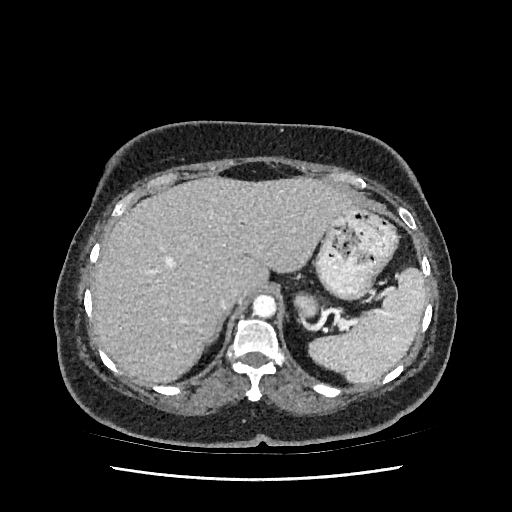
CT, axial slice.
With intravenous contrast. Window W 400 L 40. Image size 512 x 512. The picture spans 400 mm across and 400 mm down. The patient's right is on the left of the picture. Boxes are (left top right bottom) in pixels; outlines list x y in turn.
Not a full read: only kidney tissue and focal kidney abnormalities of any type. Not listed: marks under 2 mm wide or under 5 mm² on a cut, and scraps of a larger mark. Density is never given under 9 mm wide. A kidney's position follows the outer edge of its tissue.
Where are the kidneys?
This slice is less than 3 cm above the level of the kidneys and shows no kidney.
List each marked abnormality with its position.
None.